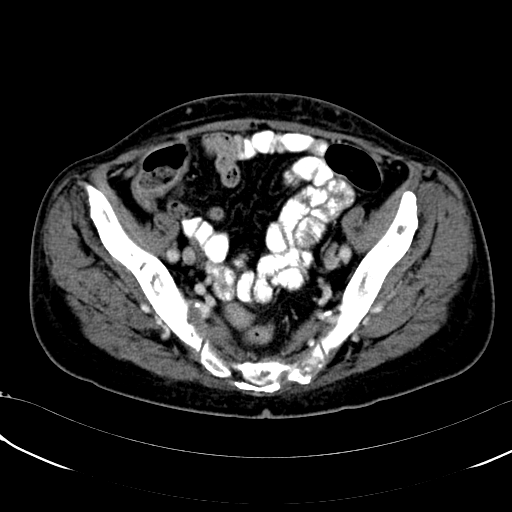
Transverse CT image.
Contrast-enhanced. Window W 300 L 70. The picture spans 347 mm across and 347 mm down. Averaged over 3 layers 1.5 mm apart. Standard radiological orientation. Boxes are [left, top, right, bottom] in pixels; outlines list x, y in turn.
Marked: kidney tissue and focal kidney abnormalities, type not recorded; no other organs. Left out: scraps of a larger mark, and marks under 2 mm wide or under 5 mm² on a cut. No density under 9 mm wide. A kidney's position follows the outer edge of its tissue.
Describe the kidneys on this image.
This slice is about 9 cm below the level of the kidneys and shows no kidney.